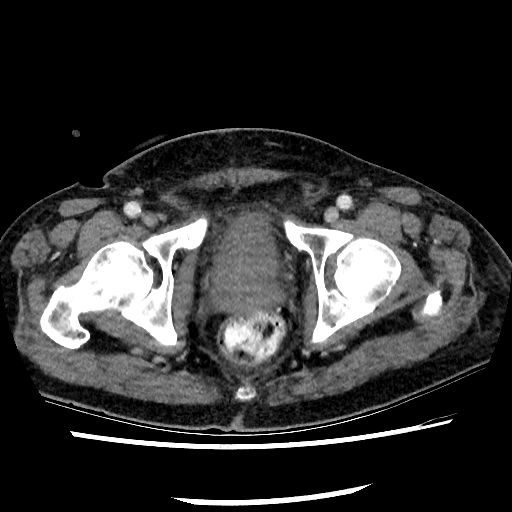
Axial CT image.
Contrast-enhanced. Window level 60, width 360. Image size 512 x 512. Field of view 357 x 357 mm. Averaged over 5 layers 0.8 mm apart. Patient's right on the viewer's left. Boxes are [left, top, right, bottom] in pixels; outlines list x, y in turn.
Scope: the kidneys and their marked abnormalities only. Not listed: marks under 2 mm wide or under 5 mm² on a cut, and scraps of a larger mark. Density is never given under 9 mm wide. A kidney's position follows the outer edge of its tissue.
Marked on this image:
No kidney is on this slice, which lies about 12 cm below the level of the kidneys.